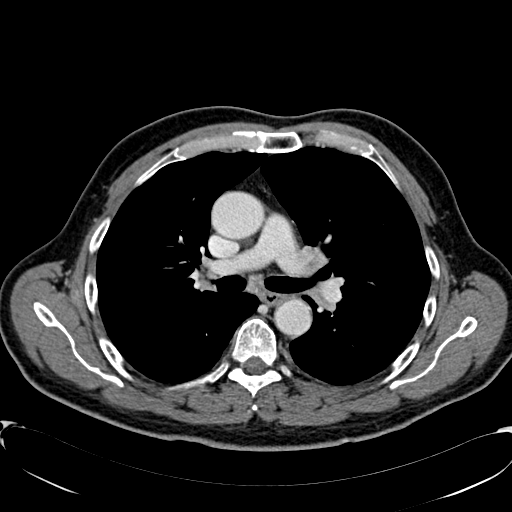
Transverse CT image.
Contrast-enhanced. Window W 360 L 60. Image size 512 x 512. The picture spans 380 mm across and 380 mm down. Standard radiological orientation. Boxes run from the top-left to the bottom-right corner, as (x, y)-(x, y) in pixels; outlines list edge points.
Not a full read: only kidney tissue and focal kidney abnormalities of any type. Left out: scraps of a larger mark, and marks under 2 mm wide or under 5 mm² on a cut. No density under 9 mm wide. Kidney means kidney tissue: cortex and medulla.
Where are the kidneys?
This slice is roughly 15 cm above the level of the kidney and shows no kidney.
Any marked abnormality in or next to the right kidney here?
No.
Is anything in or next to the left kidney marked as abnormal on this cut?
No.